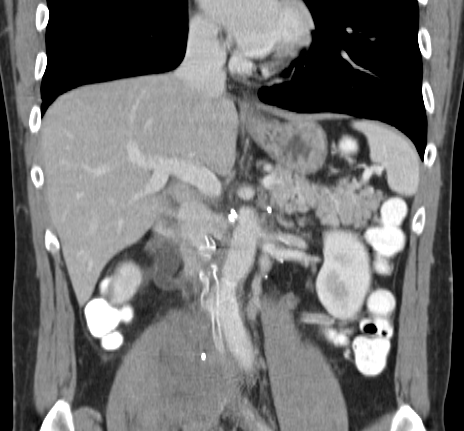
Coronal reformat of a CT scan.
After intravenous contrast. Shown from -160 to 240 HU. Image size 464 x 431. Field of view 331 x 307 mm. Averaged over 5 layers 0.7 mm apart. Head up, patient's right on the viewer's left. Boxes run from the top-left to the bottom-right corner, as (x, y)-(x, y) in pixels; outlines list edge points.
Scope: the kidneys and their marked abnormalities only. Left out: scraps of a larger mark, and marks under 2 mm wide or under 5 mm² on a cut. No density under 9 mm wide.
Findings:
Right kidney tissue: (111, 260)-(144, 303). Left kidney (314, 227)-(373, 323).
No abnormality is recorded in either kidney on this cut.